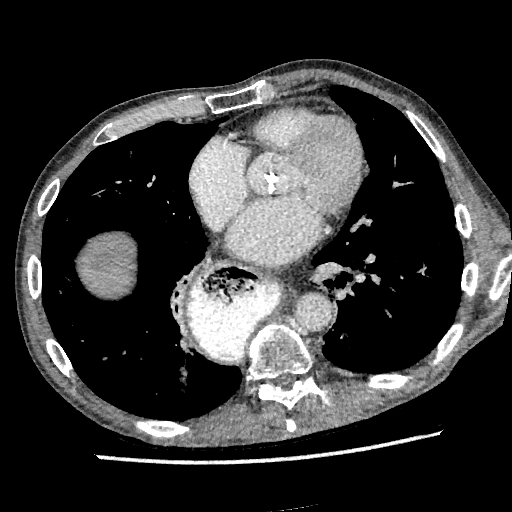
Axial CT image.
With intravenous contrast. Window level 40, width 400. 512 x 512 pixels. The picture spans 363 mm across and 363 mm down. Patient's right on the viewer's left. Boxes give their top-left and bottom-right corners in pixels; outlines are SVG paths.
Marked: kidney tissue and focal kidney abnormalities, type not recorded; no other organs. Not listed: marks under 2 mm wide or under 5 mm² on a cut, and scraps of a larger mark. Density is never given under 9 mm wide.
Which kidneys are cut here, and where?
This slice is about 6 cm above the level of the kidneys and shows no kidney.
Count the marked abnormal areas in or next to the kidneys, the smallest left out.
None.